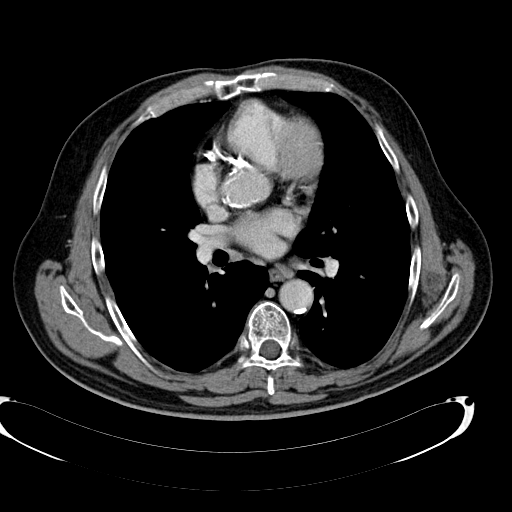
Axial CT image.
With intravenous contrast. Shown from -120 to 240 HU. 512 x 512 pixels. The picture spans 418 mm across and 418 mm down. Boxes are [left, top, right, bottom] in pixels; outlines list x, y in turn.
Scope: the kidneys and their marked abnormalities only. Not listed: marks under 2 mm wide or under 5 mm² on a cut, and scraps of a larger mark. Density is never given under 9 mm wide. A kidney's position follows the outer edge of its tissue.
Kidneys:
No kidney is on this slice, which lies about 14 cm above the level of the kidneys.